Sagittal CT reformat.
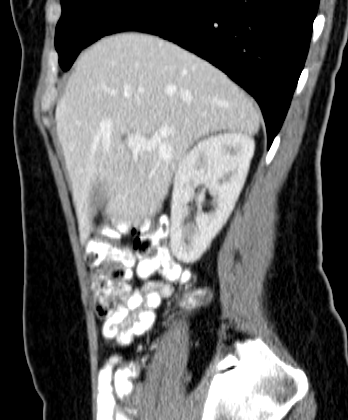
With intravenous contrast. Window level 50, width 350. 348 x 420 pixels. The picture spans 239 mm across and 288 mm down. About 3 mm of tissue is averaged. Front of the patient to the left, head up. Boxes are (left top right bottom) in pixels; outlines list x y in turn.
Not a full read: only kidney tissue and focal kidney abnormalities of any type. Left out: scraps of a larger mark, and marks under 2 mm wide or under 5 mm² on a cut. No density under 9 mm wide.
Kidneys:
Right kidney tissue: (167 130 256 267).
No focal abnormality is marked in the right kidney on this image.